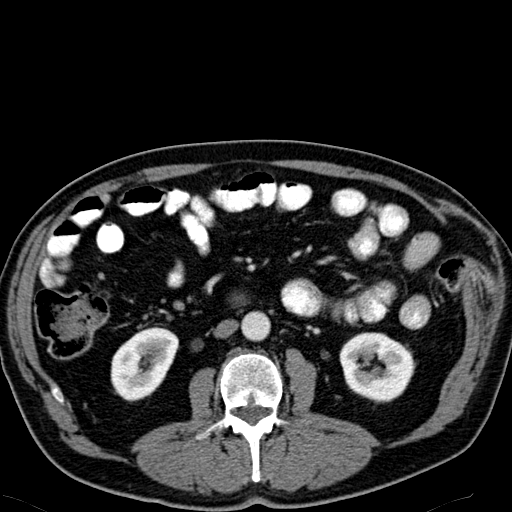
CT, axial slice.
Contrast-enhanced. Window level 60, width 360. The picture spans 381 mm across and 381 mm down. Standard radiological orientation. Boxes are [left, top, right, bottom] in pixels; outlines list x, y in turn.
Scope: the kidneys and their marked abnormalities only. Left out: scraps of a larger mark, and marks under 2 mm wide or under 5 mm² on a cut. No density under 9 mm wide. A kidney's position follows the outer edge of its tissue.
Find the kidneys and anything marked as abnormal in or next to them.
Right kidney tissue: outline [154, 327, 163, 328, 178, 337, 179, 349, 177, 350, 175, 359, 173, 360, 171, 367, 168, 369, 163, 382, 155, 391, 141, 399, 125, 399, 123, 396, 118, 394, 116, 388, 114, 387, 112, 379, 113, 357, 118, 349, 122, 345, 127, 343, 137, 333], at the level of its lower pole. Left kidney tissue: outline [368, 332, 378, 332, 390, 337, 397, 343, 402, 344, 413, 356, 414, 372, 411, 376, 409, 384, 404, 389, 402, 394, 397, 396, 395, 399, 389, 400, 388, 402, 379, 402, 378, 400, 367, 398, 366, 396, 357, 394, 351, 388, 349, 388, 347, 381, 345, 380, 343, 367, 341, 366, 340, 353, 344, 345, 352, 337, 360, 335, 361, 333], at the level of its lower pole.
No focal abnormality is marked in the right kidney on this image.